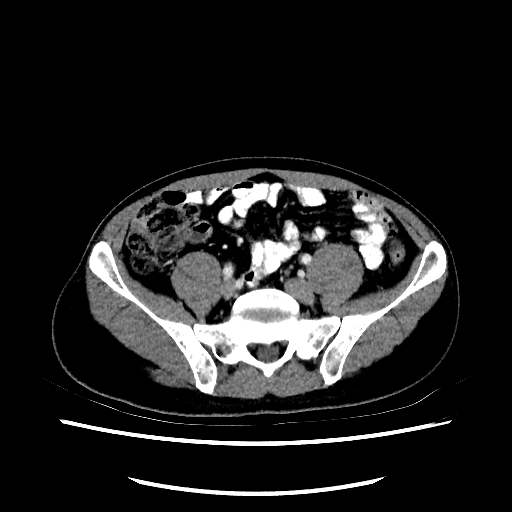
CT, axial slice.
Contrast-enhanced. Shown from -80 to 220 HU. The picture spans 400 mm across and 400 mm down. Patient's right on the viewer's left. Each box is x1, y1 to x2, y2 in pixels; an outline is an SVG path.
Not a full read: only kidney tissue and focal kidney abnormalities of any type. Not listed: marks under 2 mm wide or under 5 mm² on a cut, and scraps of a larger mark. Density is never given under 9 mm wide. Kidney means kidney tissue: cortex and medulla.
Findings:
This slice is roughly 8 cm below the level of the kidneys and shows no kidney.